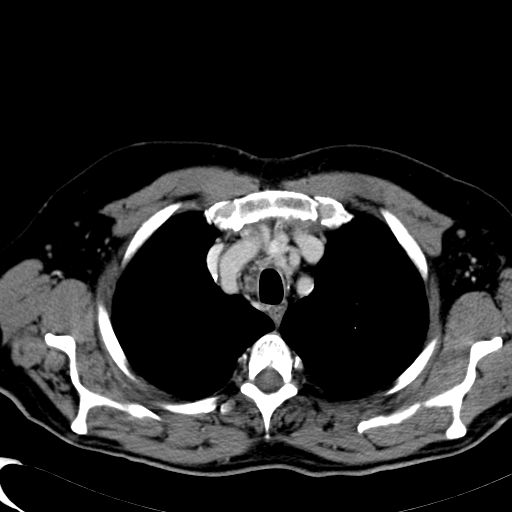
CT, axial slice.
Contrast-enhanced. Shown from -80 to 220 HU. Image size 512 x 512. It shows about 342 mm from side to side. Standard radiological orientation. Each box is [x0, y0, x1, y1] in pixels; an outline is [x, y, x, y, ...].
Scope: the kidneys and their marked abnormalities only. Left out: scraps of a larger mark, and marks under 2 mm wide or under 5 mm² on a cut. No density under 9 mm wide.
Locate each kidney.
This slice is about 23 cm above the level of the kidneys and shows no kidney.
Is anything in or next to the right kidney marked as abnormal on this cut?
No.
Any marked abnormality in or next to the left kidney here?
No.